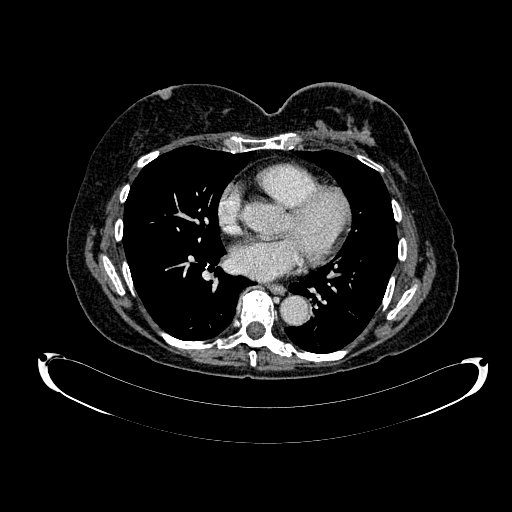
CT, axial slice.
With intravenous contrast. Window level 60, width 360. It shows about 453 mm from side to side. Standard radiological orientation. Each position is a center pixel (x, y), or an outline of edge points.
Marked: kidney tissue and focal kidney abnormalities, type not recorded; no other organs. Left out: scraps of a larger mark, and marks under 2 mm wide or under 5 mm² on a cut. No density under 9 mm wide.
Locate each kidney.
The slice lies above the level of the kidneys, by about 12 cm; no kidney tissue is cut.
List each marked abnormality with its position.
None.